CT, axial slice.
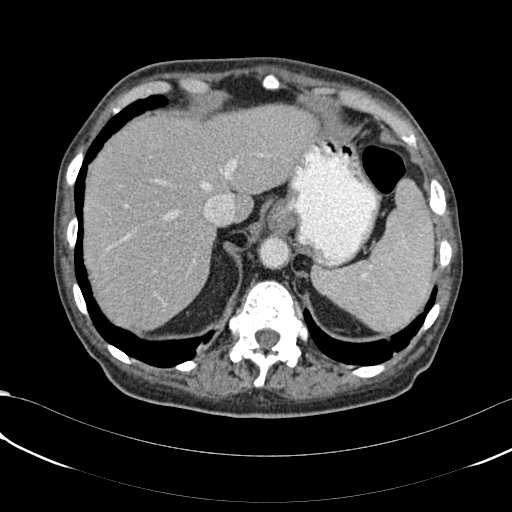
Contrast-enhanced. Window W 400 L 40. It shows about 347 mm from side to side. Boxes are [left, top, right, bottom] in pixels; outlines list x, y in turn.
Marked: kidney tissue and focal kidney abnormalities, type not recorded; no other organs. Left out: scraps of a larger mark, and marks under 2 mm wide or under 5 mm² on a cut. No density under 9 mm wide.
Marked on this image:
This slice is less than 3 cm above the level of the kidneys and shows no kidney.